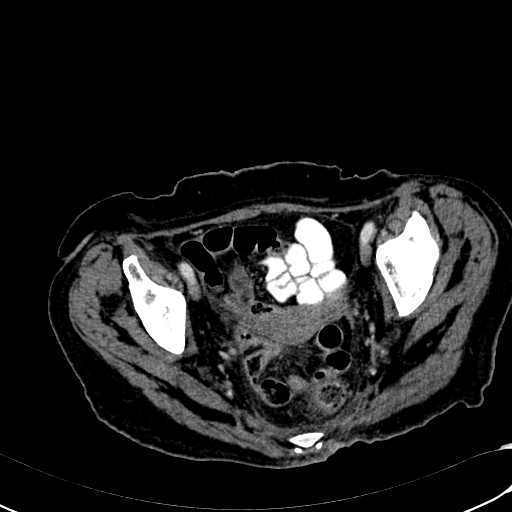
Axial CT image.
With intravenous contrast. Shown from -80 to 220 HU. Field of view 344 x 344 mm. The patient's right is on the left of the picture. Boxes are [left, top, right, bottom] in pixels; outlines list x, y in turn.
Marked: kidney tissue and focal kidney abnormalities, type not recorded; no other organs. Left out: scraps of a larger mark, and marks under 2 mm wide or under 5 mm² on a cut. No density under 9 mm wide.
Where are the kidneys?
This slice is roughly 13 cm below the level of the kidneys and shows no kidney.
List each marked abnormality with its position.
None.